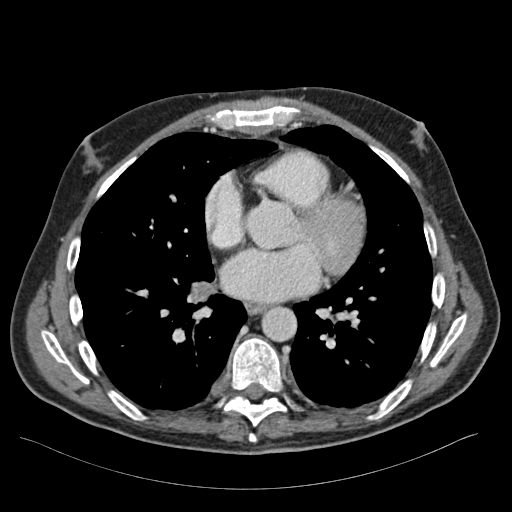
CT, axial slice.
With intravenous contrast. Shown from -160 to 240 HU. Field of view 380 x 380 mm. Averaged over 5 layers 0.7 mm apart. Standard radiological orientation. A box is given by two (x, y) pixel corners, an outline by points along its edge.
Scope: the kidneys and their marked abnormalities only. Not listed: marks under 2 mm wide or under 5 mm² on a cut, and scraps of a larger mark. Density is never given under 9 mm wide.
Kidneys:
The slice lies above the level of the kidneys, by roughly 11 cm; no kidney tissue is cut.